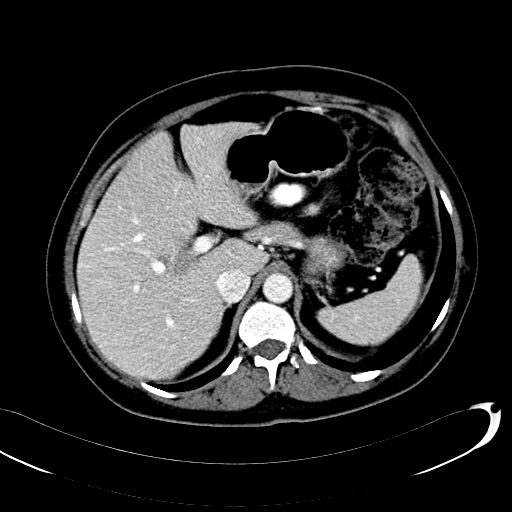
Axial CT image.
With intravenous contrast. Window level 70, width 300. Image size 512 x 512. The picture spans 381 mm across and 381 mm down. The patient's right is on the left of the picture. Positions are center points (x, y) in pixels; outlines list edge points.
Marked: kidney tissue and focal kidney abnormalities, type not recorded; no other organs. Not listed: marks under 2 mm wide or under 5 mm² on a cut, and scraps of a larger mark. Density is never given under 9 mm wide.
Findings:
No kidney is on this slice, which lies less than 3 cm above the level of the kidneys.